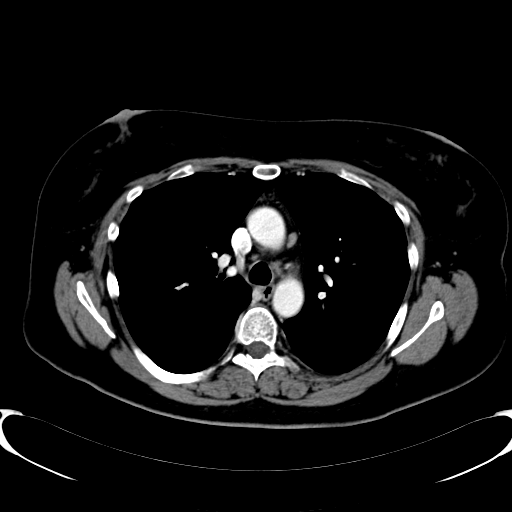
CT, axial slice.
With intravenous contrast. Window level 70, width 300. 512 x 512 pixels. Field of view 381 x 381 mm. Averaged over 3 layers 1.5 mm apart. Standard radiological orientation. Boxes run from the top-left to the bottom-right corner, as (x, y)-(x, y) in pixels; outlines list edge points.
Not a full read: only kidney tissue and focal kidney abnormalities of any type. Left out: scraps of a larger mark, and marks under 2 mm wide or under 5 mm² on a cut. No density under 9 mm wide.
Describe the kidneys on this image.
The slice lies above the level of the kidneys, by roughly 18 cm; no kidney tissue is cut.